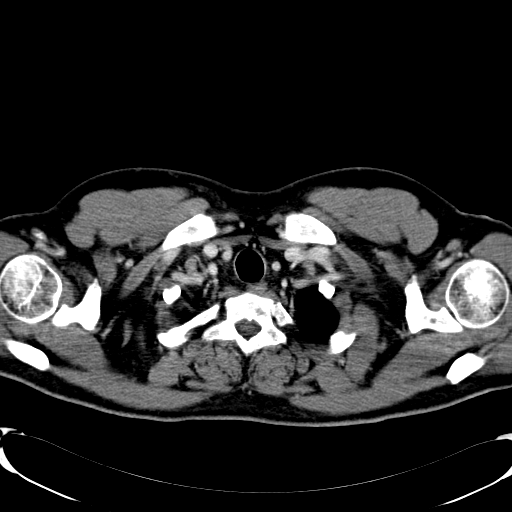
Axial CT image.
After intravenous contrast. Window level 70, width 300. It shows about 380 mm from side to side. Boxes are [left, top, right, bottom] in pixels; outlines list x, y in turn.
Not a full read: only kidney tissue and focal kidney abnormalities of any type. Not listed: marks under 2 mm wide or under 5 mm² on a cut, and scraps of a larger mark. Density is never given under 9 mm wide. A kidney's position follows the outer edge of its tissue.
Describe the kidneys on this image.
This slice is roughly 24 cm above the level of the kidneys and shows no kidney.